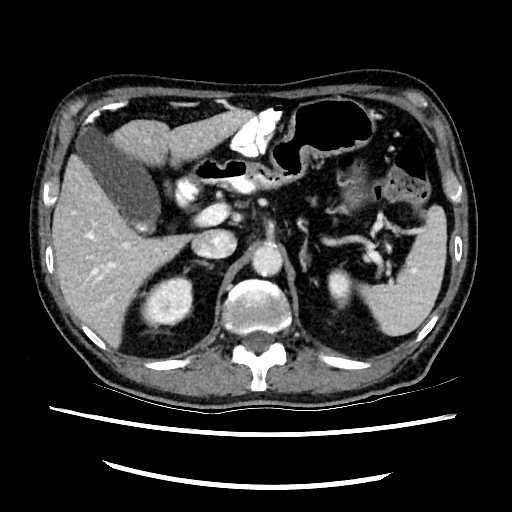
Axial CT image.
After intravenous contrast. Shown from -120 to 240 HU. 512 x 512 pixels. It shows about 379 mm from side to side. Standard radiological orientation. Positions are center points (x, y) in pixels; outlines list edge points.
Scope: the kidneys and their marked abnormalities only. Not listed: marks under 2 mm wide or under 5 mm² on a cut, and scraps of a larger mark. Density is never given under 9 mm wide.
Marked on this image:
Right kidney tissue: outline (174, 278) (184, 278) (185, 280) (188, 280) (192, 285) (192, 307) (190, 308) (189, 312) (176, 323) (151, 324) (147, 322) (142, 313) (142, 308) (146, 302) (147, 296) (150, 294) (151, 290) (161, 282) (173, 280); the slice crosses its upper pole. Left kidney tissue: outline (335, 270) (342, 270) (343, 272) (346, 273) (350, 277) (351, 281) (350, 299) (343, 308) (339, 308) (338, 305) (336, 304) (336, 302) (332, 299) (330, 289) (328, 288) (328, 277), cut through its upper pole.
No focal abnormality is marked in either kidney on this image.